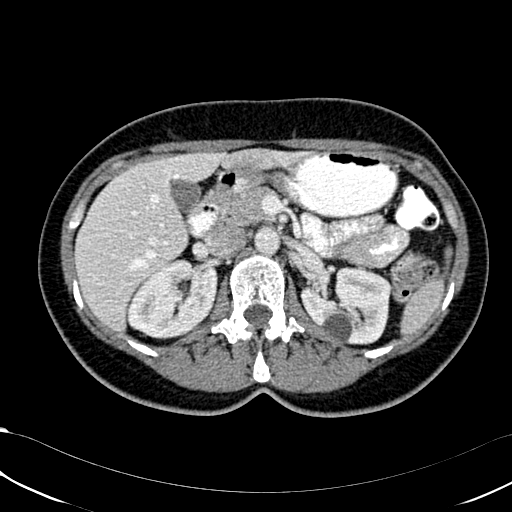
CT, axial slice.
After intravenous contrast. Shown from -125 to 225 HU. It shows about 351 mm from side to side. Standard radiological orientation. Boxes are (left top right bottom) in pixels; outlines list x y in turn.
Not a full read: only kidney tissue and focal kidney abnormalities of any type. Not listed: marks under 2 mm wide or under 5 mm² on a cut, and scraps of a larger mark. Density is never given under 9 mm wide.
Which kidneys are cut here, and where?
Right kidney (126 259 219 340), at the level of its middle third. Left kidney tissue: in two parts, outline (306 288 312 289 329 302 333 302 335 307 338 309 339 313 338 314 333 314 326 318 321 326 316 323 307 313 303 304 302 292) and outline (349 267 352 269 365 270 367 272 373 273 381 277 388 283 391 289 389 296 388 317 385 329 381 337 371 344 354 345 347 342 352 334 353 326 349 318 341 311 344 309 345 306 337 294 336 276 339 270), at the level of its middle third.
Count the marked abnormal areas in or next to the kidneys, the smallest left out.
One.
22 x 20 mm lesion of the left kidney, posteromedial part, outline (338 313 343 313 347 315 353 325 352 335 350 339 345 343 339 343 335 340 330 339 321 328 321 325 325 318 332 314 337 314); attenuation near 5 HU, near water density, hypodense to the adjacent parenchyma (140 HU).
The right kidney shows no marked lesion here.